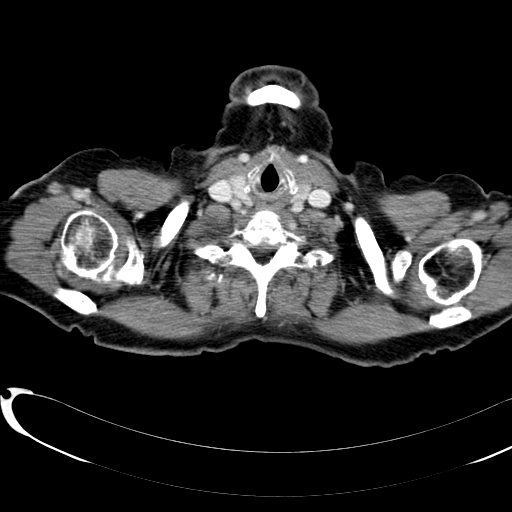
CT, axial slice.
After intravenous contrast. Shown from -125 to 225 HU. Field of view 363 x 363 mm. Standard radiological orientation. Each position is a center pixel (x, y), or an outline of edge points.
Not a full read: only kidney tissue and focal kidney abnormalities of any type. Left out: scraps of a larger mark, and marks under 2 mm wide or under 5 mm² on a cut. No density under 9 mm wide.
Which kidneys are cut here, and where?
No kidney is on this slice, which lies roughly 27 cm above the level of the kidneys.
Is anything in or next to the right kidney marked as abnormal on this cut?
No.
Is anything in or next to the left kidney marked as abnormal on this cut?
No.